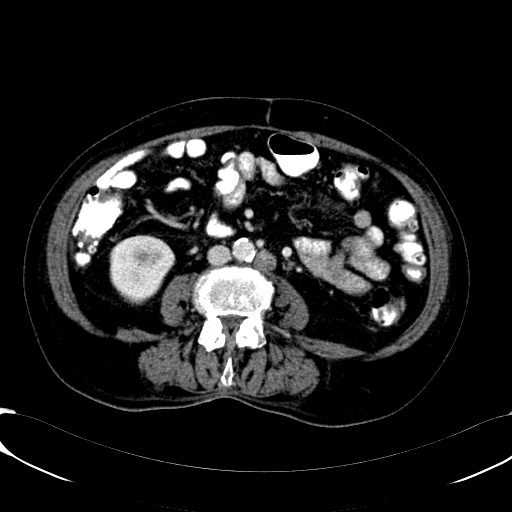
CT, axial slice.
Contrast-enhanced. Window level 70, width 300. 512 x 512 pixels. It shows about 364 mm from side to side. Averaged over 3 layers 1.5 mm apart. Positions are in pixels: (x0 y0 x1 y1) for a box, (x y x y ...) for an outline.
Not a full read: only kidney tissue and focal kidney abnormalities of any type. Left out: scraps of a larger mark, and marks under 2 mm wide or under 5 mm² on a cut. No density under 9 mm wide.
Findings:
Right kidney tissue: (109 234 177 304), cut through its lower third. The left kidney is not seen on this cut.
The right kidney shows no marked abnormality here.